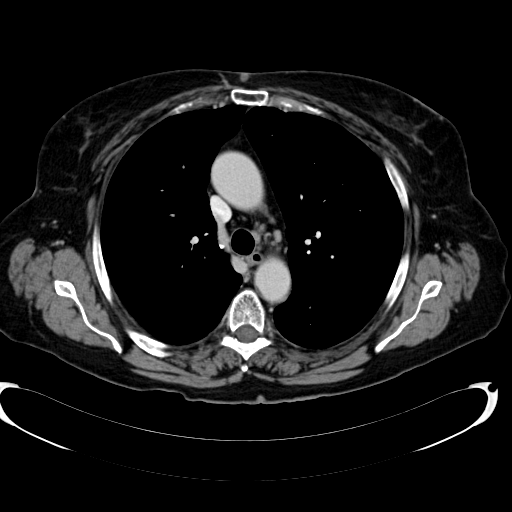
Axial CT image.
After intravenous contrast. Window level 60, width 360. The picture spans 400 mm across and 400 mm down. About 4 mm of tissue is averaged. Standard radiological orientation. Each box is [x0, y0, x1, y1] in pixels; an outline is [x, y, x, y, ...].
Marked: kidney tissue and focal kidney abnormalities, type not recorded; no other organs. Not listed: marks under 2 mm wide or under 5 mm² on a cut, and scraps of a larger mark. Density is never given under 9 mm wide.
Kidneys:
This slice is roughly 20 cm above the level of the kidneys and shows no kidney.